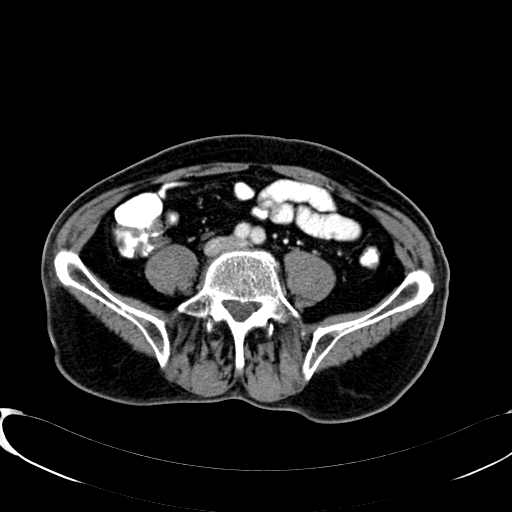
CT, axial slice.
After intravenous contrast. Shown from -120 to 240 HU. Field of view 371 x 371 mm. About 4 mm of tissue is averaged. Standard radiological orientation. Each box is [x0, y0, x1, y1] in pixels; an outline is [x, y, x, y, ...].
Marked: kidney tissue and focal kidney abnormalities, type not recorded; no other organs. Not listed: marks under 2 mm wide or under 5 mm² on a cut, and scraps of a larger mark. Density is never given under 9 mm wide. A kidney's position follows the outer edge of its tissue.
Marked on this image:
This slice is about 6 cm below the level of the kidneys and shows no kidney.